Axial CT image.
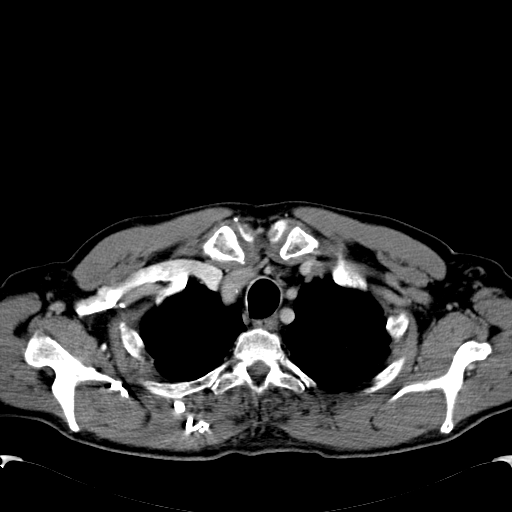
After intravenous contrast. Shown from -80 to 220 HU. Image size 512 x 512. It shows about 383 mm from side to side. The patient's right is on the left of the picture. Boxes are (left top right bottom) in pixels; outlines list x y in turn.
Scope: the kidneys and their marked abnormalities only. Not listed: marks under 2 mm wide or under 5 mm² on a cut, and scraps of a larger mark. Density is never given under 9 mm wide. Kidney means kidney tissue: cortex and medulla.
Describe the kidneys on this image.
No kidney is on this slice, which lies roughly 23 cm above the level of the kidneys.